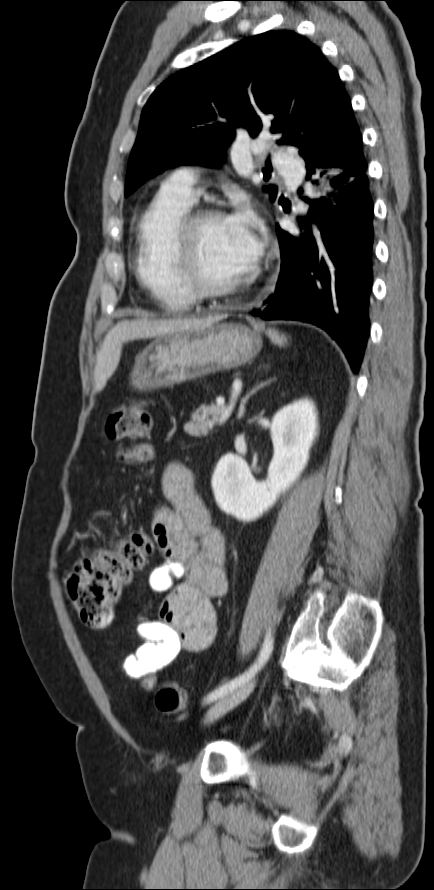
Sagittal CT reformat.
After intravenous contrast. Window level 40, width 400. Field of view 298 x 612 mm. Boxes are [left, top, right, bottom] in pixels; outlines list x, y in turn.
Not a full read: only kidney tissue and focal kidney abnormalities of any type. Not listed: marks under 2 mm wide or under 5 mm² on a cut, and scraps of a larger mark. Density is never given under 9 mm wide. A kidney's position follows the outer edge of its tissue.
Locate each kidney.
Left kidney tissue: outline [303, 400, 312, 401, 318, 412, 316, 435, 314, 438, 314, 443, 310, 450, 310, 460, 297, 481, 284, 489, 269, 508, 251, 521, 238, 521, 223, 510, 217, 503, 217, 498, 213, 488, 212, 478, 214, 475, 218, 459, 225, 454, 234, 454, 237, 456, 241, 456, 247, 463, 251, 475, 256, 480, 262, 480, 265, 478, 269, 471, 269, 467, 273, 458, 272, 422, 274, 416, 280, 409, 286, 405].
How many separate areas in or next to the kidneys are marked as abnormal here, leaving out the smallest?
None to list on this cut.